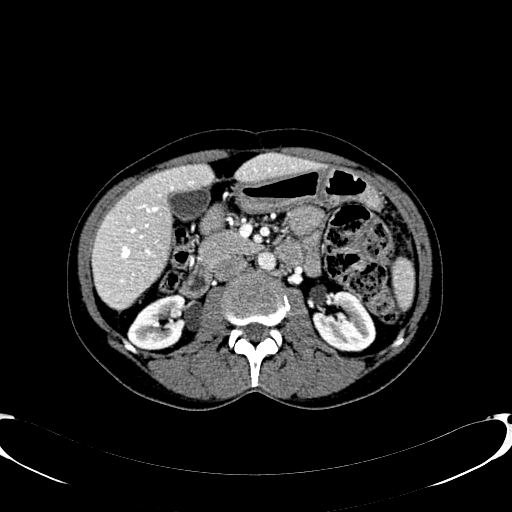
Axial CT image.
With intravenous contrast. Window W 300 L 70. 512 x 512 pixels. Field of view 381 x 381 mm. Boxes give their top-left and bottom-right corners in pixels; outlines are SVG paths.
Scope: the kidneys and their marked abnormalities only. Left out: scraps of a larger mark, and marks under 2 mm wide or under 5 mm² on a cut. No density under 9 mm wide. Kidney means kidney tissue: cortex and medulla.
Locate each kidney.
Right kidney tissue: outline M171 296H179L183 298V313L181 314L180 318L170 316H166L162 318L160 321V324L164 325L169 322L175 323L176 321L183 320L184 324L183 329L181 330L180 339L171 347L157 349L156 351H146L145 349L134 347L130 343L129 338H127V333L131 325L136 320L138 314L146 306L152 304L153 302L158 301L161 298Z. Left kidney tissue: outline M339 292L351 293L359 298L361 304L370 314L372 322L374 323L376 332L375 340L372 342L370 347L364 349L363 351H341L340 349L332 347L320 336L316 329V326L313 323L314 313H323L325 317L332 316L336 320L342 319L348 316L347 313L341 309L339 305H335L334 294Z, at the level of its middle third.
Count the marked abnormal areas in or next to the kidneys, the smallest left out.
None.
No focal abnormality is recorded in either kidney on this cut.